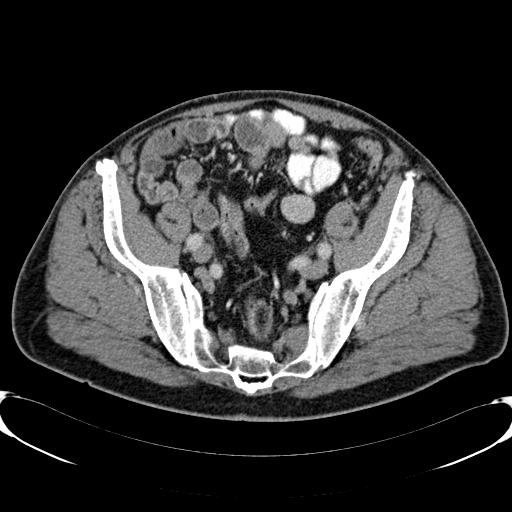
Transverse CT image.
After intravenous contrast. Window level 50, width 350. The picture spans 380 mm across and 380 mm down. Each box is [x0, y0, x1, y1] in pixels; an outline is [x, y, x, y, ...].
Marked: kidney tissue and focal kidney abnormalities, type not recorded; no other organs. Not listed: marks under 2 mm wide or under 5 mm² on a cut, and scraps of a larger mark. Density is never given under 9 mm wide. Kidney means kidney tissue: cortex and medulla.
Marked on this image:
The slice lies below the level of the kidneys, by roughly 9 cm; no kidney tissue is cut.